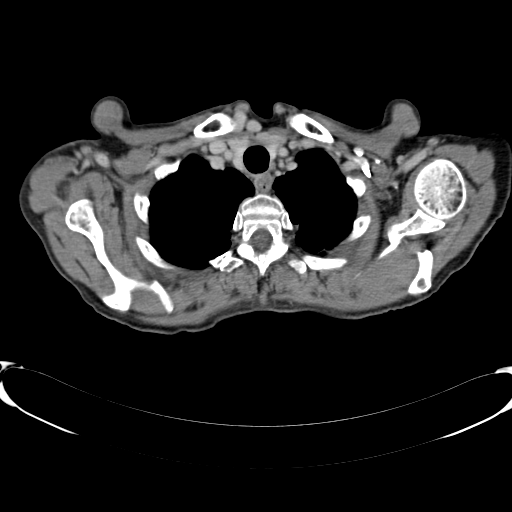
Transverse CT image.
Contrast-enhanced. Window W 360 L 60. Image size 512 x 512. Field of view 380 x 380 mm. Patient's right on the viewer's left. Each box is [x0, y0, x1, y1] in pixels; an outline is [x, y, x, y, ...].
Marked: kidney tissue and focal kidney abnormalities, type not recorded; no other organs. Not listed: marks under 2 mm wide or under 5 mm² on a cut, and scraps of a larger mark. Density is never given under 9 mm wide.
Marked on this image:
The slice lies above the level of the kidneys, by about 21 cm; no kidney tissue is cut.